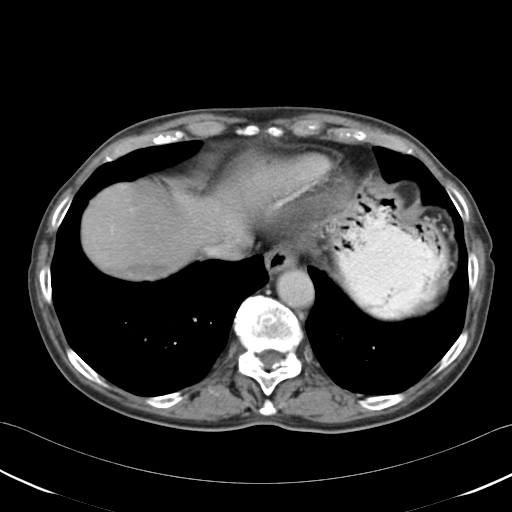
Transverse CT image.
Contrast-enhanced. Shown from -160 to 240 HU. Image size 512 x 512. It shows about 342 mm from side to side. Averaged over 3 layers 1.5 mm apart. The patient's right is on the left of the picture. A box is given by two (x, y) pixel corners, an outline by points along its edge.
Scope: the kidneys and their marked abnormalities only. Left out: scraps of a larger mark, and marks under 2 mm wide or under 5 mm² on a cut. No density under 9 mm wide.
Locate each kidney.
No kidney is on this slice, which lies roughly 6 cm above the level of the kidneys.
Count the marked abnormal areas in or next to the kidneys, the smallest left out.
None.